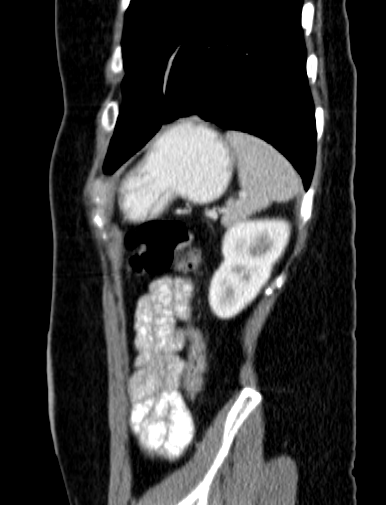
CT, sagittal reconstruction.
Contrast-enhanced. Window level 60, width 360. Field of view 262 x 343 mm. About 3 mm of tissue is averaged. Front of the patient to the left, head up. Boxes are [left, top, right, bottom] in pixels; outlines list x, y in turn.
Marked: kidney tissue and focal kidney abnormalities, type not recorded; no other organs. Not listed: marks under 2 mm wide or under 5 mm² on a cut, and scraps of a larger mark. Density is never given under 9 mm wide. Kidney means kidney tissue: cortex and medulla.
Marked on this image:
Left kidney tissue: outline [260, 219, 279, 220, 287, 224, 289, 226, 288, 241, 279, 260, 272, 268, 269, 279, 254, 300, 236, 315, 228, 319, 222, 319, 216, 316, 208, 306, 210, 300, 209, 291, 213, 277, 220, 267, 224, 258, 222, 254, 222, 243, 224, 236, 226, 232, 234, 226, 244, 222].
No focal abnormality is marked in the left kidney on this image.